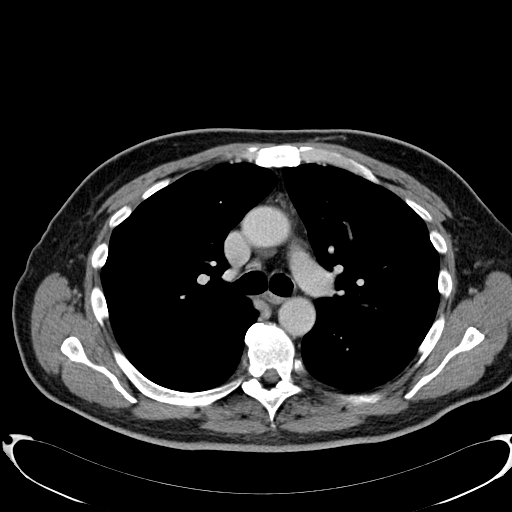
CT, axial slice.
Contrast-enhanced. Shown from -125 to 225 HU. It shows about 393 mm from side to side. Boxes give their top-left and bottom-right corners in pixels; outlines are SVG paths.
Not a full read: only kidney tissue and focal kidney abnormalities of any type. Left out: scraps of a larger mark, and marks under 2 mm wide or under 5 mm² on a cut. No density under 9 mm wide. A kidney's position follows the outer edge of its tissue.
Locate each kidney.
The slice lies above the level of the kidneys, by roughly 19 cm; no kidney tissue is cut.
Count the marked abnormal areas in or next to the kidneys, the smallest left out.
None.